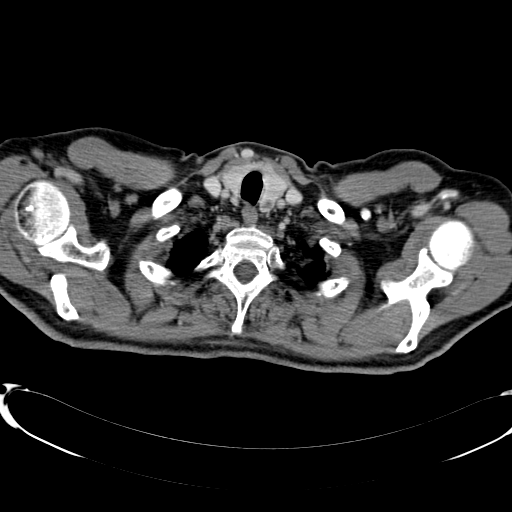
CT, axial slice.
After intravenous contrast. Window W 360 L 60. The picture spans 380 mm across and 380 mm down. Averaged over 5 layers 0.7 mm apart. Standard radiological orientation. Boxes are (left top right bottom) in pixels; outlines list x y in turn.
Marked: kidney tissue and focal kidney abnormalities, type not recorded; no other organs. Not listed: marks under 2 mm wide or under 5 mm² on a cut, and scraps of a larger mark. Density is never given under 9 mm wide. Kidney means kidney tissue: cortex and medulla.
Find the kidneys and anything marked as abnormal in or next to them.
No kidney is on this slice, which lies about 31 cm above the level of the kidney.